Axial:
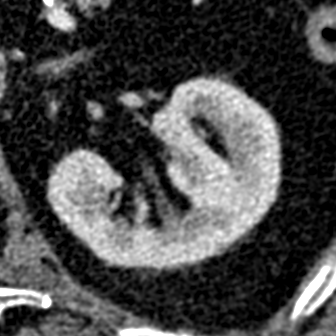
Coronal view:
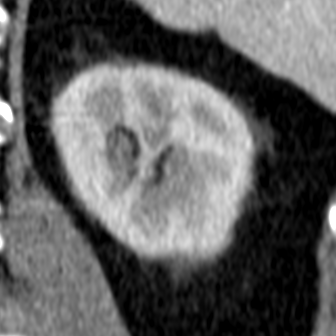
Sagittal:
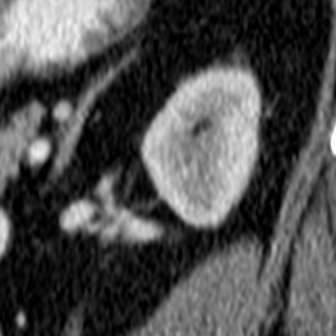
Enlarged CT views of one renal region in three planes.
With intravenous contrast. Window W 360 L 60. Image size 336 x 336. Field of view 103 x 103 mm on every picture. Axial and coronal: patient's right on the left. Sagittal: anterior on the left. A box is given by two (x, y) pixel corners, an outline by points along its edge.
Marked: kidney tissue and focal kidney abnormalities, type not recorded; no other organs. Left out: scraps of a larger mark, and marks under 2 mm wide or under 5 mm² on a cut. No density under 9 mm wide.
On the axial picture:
Left kidney (46, 76)-(285, 271); the slice crosses its middle third.
The left kidney shows no marked focal lesion here.
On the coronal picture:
Left kidney (49, 59)-(255, 264).
No focal abnormality is marked in the left kidney on this image.
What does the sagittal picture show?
Left kidney tissue: (139, 60)-(260, 231).
No focal abnormality is marked in the left kidney on this image.